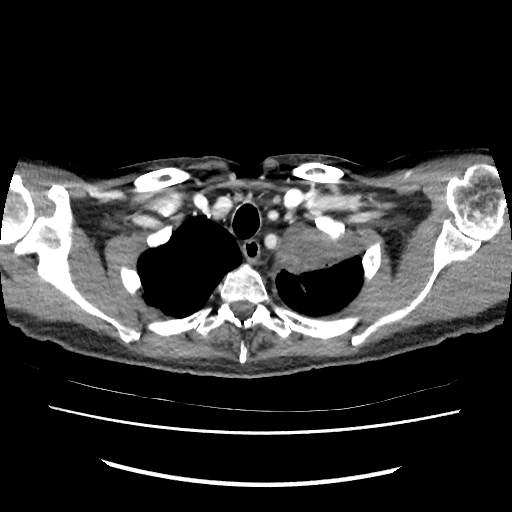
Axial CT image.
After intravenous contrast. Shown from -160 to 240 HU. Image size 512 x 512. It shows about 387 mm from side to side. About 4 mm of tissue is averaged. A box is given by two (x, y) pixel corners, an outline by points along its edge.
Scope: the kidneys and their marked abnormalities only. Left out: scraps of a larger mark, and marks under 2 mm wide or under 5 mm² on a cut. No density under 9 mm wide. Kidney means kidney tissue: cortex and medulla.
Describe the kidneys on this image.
The slice lies above the level of the kidney, by about 25 cm; no kidney tissue is cut.